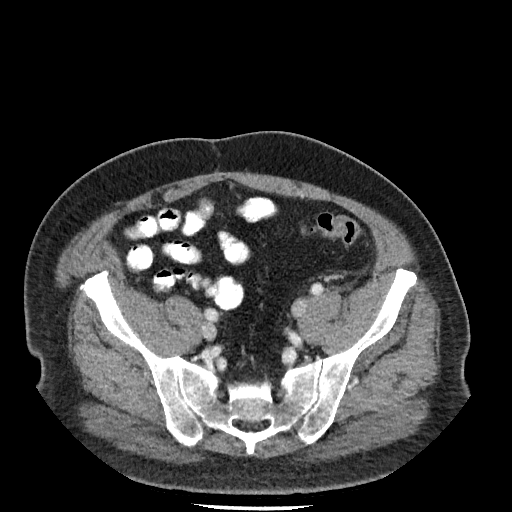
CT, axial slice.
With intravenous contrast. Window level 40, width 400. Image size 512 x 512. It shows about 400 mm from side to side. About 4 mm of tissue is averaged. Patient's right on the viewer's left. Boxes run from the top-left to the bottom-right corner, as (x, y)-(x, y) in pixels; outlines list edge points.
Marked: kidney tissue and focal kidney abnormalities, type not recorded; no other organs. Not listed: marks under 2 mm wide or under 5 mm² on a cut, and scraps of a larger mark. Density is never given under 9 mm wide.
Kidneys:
The slice lies below the level of the kidney, by roughly 8 cm; no kidney tissue is cut.